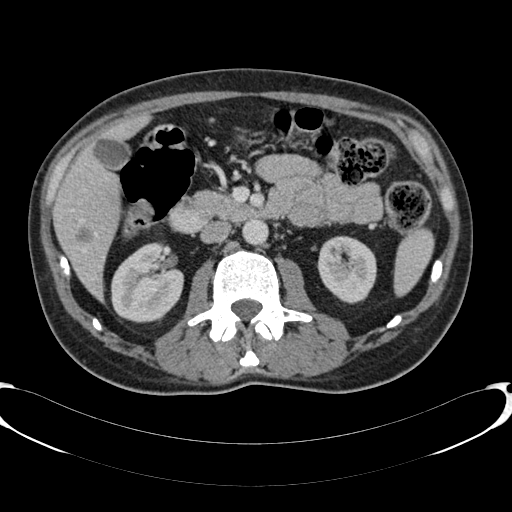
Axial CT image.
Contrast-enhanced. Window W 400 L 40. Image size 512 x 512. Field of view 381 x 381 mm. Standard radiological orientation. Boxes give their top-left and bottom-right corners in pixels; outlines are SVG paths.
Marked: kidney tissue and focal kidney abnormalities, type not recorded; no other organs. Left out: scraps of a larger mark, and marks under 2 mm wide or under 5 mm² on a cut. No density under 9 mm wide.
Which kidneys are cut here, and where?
Right kidney tissue: x1=109 y1=241 x2=186 y2=325, cut through its mid portion. Left kidney x1=315 y1=235 x2=379 y2=306.
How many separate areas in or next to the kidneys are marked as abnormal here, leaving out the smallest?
None.
No focal abnormality is marked in either kidney on this image.